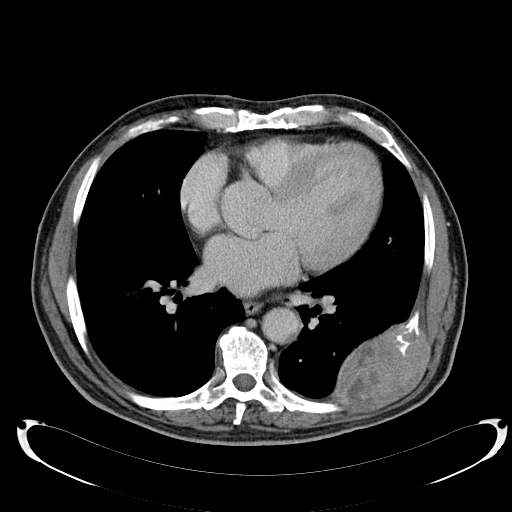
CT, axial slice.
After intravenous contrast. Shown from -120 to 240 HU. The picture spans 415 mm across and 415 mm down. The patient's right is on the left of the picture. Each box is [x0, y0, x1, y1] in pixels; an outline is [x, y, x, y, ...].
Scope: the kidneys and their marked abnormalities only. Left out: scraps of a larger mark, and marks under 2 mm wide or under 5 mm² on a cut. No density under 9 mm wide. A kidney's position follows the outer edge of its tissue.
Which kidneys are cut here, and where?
The slice lies above the level of the kidneys, by about 14 cm; no kidney tissue is cut.
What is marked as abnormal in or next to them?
None.